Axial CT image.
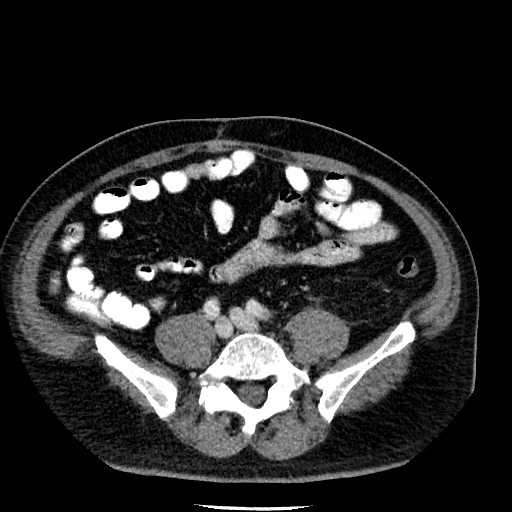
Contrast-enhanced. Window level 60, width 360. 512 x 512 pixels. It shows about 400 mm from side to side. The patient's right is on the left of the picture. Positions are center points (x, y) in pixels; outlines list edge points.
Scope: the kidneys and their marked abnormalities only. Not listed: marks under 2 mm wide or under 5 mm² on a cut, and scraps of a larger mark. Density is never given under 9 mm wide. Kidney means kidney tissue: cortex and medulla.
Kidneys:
This slice is roughly 3 cm below the level of the kidney and shows no kidney.